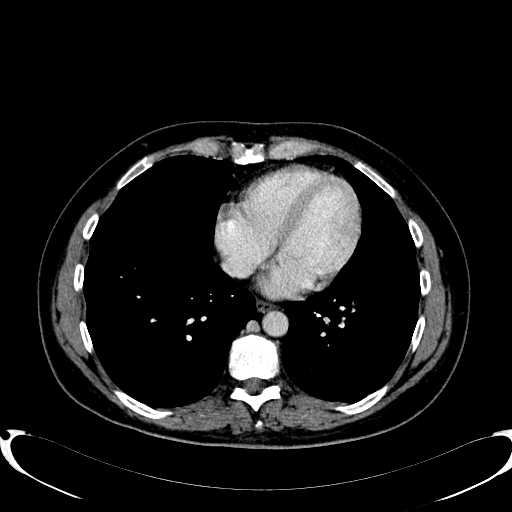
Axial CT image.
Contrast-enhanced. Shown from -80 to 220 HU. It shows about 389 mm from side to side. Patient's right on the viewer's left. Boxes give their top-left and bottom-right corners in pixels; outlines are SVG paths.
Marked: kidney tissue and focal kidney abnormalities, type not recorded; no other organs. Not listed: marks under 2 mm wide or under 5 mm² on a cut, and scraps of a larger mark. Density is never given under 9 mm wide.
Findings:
This slice is roughly 8 cm above the level of the kidneys and shows no kidney.